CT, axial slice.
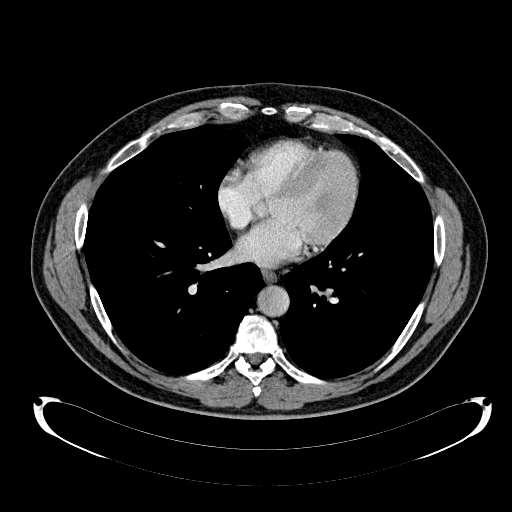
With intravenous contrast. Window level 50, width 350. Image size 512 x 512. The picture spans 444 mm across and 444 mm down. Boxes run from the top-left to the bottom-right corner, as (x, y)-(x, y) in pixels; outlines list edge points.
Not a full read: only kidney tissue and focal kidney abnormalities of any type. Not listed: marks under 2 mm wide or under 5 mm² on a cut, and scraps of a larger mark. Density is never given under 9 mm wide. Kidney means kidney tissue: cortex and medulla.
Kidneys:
No kidney is on this slice, which lies roughly 12 cm above the level of the kidneys.